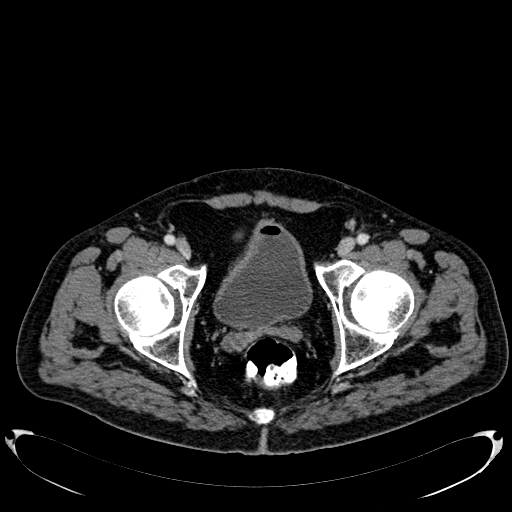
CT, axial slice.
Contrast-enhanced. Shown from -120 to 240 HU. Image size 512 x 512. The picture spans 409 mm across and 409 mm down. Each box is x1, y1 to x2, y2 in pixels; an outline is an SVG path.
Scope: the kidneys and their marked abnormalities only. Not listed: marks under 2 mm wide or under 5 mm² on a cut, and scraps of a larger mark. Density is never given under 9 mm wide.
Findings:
The slice lies below the level of the kidneys, by about 17 cm; no kidney tissue is cut.